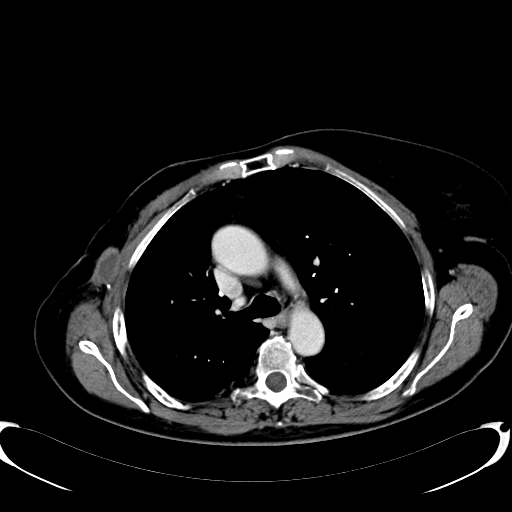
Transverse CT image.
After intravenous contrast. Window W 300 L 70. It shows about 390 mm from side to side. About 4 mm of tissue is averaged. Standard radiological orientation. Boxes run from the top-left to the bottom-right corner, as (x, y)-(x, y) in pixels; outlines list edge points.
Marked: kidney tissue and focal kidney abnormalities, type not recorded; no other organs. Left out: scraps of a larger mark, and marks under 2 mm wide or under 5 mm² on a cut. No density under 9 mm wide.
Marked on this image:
This slice is about 18 cm above the level of the kidney and shows no kidney.